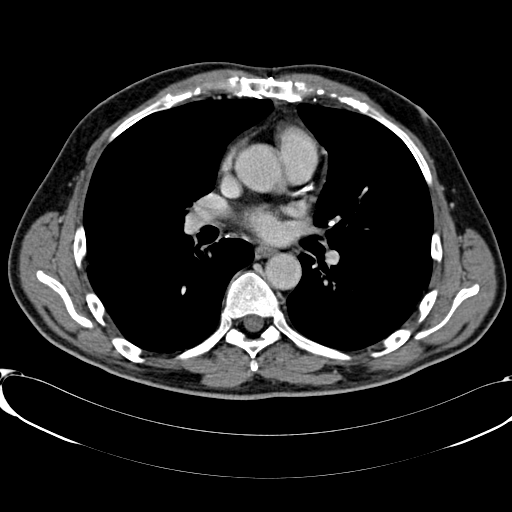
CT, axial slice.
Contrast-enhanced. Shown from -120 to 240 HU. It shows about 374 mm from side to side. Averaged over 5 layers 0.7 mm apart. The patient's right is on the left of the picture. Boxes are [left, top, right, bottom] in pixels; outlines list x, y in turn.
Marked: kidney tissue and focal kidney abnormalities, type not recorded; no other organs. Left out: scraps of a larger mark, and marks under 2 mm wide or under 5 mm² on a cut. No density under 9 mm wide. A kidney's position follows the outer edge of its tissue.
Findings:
No kidney is on this slice, which lies roughly 12 cm above the level of the kidneys.